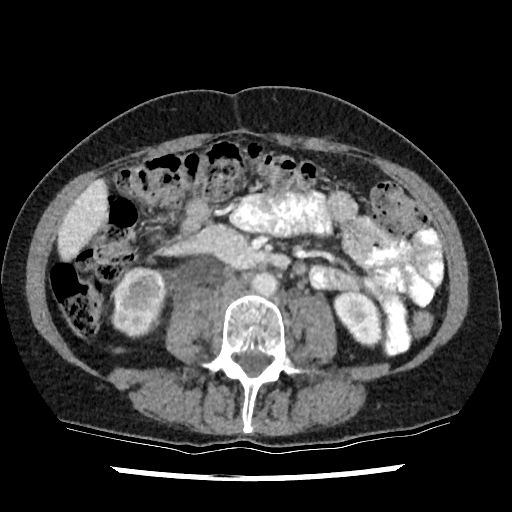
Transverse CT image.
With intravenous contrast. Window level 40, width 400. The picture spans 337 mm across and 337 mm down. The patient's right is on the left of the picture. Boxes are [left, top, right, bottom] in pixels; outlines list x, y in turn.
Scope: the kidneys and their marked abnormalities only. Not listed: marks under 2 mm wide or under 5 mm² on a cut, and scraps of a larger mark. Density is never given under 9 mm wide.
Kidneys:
The right renal parenchyma is at [112, 265, 169, 339], at the level of its lower pole. The left renal parenchyma is at [334, 291, 383, 348], at the level of its lower pole.
No focal abnormality is recorded in either kidney on this cut.